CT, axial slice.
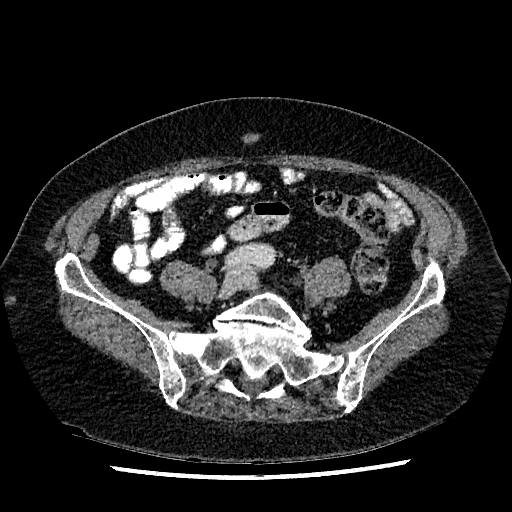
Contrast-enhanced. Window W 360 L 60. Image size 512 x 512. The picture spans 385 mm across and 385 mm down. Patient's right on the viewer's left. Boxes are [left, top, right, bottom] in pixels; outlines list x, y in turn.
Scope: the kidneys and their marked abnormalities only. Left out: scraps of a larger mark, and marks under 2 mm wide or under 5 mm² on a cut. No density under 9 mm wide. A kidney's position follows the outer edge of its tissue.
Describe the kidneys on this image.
The slice lies below the level of the kidneys, by roughly 6 cm; no kidney tissue is cut.